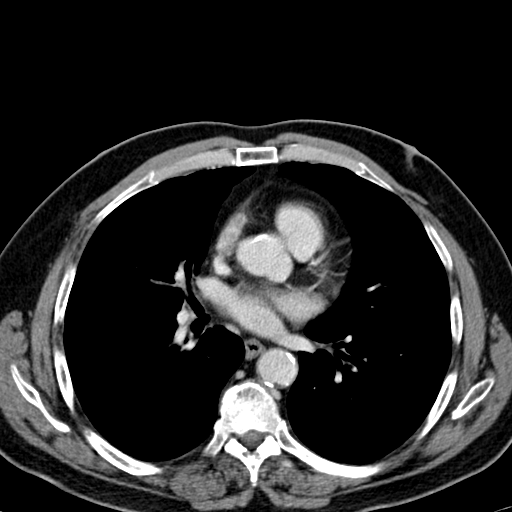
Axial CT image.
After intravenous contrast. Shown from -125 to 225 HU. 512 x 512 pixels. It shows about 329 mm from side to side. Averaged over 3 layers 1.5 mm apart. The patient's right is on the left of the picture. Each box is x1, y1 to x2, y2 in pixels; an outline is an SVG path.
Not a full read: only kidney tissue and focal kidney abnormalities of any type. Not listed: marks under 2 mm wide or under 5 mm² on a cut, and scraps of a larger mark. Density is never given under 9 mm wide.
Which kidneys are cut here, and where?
The slice lies above the level of the kidneys, by about 10 cm; no kidney tissue is cut.
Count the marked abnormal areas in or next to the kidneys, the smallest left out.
None.